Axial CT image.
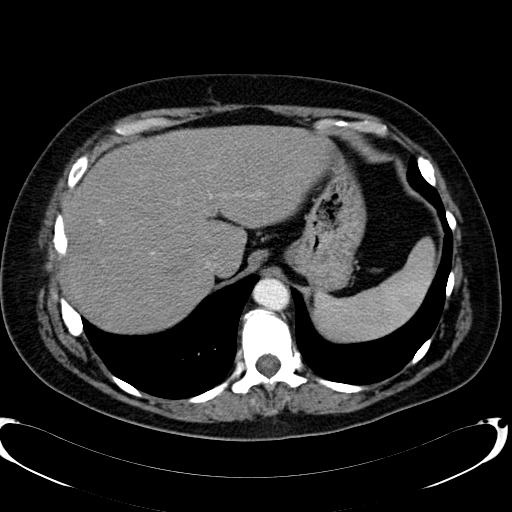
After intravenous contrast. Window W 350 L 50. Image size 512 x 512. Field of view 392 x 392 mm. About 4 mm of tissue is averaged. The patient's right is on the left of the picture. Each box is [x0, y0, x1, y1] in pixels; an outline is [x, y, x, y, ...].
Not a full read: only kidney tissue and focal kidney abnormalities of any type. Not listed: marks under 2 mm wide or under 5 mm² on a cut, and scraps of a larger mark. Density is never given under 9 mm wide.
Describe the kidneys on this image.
This slice is about 5 cm above the level of the kidneys and shows no kidney.